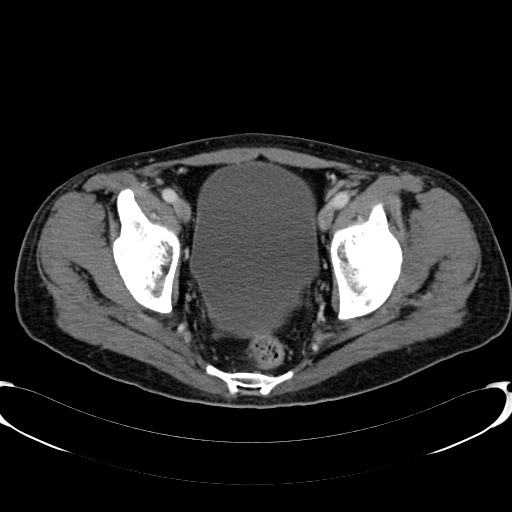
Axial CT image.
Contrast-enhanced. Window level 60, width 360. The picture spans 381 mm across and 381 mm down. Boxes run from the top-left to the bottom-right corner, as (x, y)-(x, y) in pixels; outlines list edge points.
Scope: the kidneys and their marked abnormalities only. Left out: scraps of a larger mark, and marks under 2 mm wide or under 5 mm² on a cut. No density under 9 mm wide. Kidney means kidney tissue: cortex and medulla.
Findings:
This slice is about 16 cm below the level of the kidneys and shows no kidney.